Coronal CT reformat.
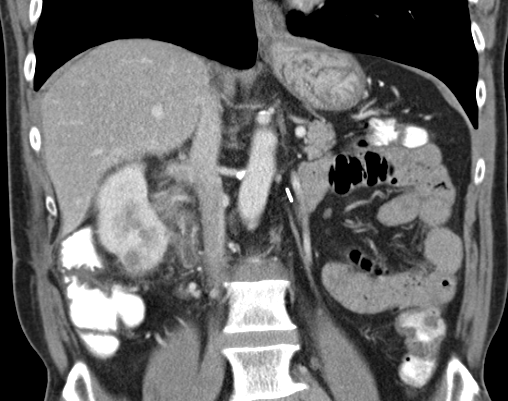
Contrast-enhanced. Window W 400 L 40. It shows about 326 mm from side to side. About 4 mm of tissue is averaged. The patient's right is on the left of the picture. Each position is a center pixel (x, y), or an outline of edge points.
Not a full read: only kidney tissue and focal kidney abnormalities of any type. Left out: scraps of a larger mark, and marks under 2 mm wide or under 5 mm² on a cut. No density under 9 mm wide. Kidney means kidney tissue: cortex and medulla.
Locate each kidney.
Right kidney tissue: outline (135, 165) (138, 165) (144, 170) (144, 182) (147, 187) (147, 200) (149, 207) (152, 210) (156, 210) (162, 225) (169, 231) (170, 239) (165, 251) (160, 259) (156, 262) (151, 262) (145, 255) (139, 254) (135, 251) (128, 252) (125, 255) (125, 260) (121, 262) (118, 256) (105, 246) (98, 232) (103, 210) (99, 199) (99, 191) (105, 181) (113, 173) (126, 166). The left kidney is not seen on this cut.
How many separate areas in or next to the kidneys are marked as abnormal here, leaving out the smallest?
Two.
The right kidney has a focal lesion of 20 x 16 mm, at center (138, 262); about 85 HU inside, lower than the kidney tissue beside it (about 145 HU).
Focal lesion of the right kidney, 9 x 3 mm, at center (150, 238).